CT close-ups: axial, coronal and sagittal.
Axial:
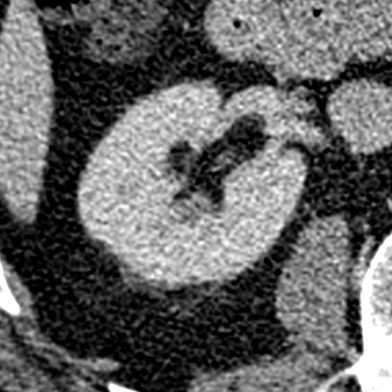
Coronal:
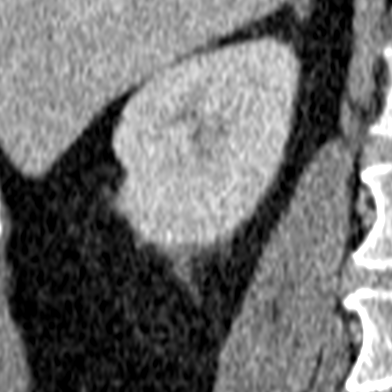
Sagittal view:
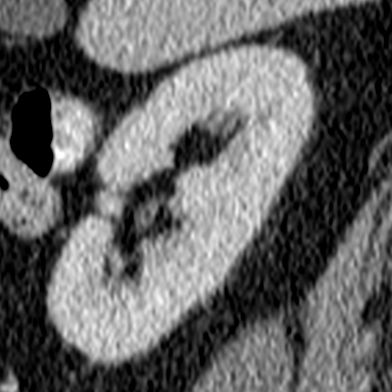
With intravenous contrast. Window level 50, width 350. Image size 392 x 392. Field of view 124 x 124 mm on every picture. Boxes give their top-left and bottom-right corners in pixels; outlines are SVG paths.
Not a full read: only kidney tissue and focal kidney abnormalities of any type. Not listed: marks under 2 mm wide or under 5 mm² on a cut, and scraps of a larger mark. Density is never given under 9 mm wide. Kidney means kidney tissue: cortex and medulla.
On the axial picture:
The right renal parenchyma is at x1=75 y1=82 x2=310 y2=289; the slice crosses its middle third.
No focal lesion is recorded in the right kidney on this cut.
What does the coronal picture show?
Right kidney x1=109 y1=31 x2=301 y2=252.
The right kidney shows no marked focal lesion here.
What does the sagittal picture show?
Right kidney tissue: x1=44 y1=40 x2=316 y2=366.
No focal abnormality is marked in the right kidney on this image.